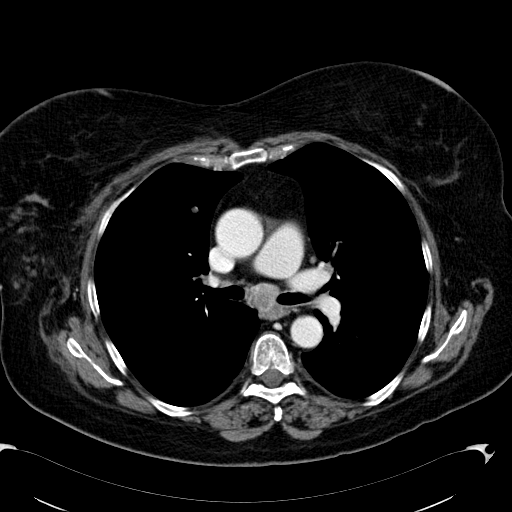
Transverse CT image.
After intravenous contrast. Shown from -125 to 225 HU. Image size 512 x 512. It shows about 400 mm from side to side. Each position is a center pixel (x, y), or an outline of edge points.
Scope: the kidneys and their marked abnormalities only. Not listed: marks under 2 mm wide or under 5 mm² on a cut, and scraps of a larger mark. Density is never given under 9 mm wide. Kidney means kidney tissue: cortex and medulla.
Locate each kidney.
This slice is roughly 13 cm above the level of the kidneys and shows no kidney.
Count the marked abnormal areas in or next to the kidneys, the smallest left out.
None.